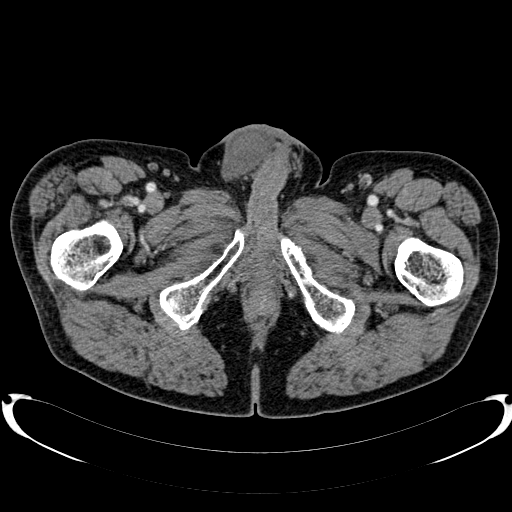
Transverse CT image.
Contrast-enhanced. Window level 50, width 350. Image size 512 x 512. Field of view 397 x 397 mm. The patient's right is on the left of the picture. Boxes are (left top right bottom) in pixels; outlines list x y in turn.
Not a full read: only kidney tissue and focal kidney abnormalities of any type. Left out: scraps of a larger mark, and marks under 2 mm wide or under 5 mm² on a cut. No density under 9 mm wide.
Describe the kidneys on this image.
No kidney is on this slice, which lies about 22 cm below the level of the kidneys.